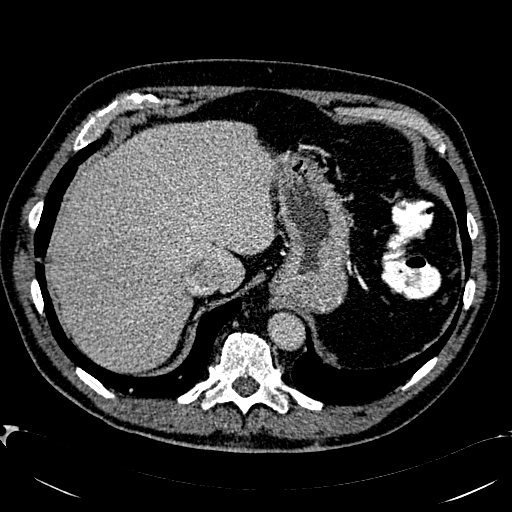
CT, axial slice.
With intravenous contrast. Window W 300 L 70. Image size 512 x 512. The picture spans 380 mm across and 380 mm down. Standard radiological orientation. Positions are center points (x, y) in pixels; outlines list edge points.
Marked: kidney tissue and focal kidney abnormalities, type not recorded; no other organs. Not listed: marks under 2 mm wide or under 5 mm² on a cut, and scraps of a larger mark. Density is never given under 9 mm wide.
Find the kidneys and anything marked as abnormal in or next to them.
No kidney is on this slice, which lies roughly 4 cm above the level of the kidney.